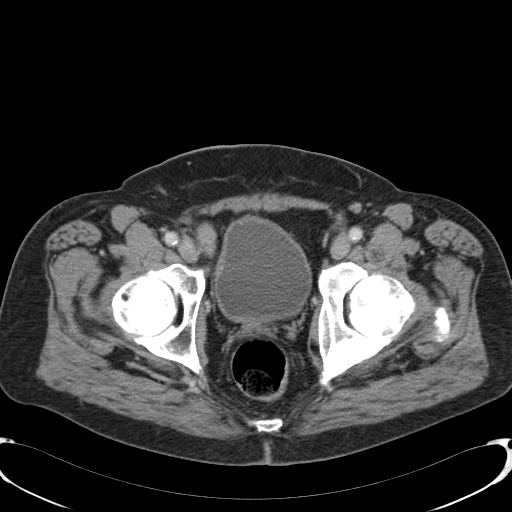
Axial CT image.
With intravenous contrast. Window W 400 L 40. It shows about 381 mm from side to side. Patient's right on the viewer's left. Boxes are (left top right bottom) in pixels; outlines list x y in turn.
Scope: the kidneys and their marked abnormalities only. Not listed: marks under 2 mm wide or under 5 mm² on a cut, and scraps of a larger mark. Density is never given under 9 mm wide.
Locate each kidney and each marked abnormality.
The slice lies below the level of the kidneys, by roughly 17 cm; no kidney tissue is cut.